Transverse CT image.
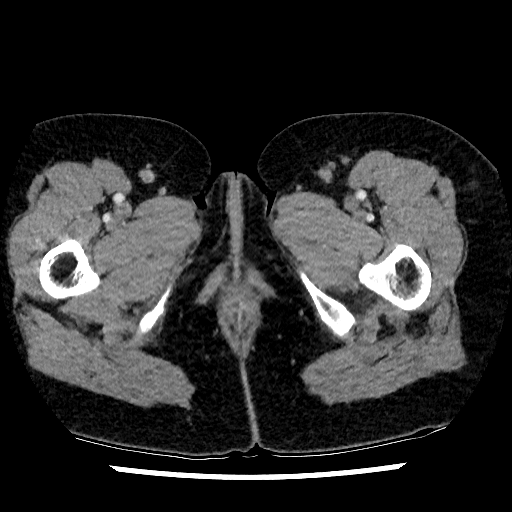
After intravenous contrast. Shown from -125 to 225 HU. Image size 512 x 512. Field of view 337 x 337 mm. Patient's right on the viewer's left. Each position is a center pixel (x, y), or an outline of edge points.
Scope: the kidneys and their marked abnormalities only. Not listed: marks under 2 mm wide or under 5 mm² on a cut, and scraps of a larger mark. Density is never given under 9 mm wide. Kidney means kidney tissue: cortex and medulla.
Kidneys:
The slice lies below the level of the kidneys, by roughly 24 cm; no kidney tissue is cut.